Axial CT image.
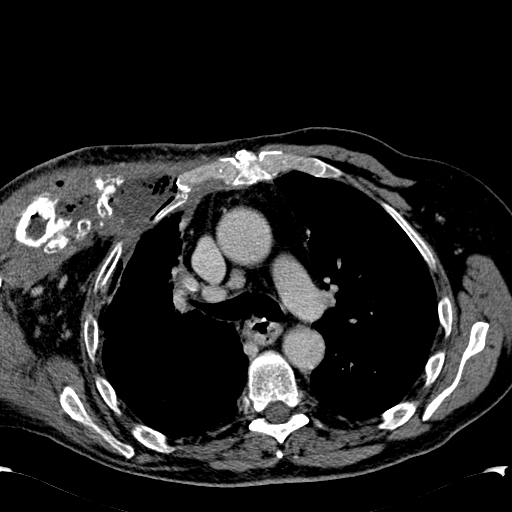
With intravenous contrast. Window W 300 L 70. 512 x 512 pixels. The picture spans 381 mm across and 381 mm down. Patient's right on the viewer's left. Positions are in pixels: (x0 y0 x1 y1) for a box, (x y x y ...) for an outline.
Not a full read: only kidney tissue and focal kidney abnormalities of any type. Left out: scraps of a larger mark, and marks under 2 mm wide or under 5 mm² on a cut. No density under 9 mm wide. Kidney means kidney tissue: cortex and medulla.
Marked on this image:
The slice lies above the level of the kidneys, by roughly 17 cm; no kidney tissue is cut.